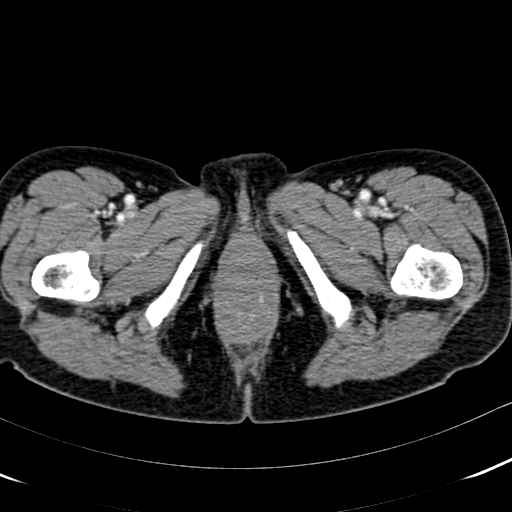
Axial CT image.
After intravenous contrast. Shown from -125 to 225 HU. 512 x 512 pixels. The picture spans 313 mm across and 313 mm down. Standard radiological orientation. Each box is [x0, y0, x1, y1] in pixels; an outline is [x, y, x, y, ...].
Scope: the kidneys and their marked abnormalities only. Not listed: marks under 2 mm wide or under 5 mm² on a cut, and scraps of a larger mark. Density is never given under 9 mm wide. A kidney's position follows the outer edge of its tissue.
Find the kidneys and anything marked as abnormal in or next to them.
No kidney is on this slice, which lies roughly 22 cm below the level of the kidneys.